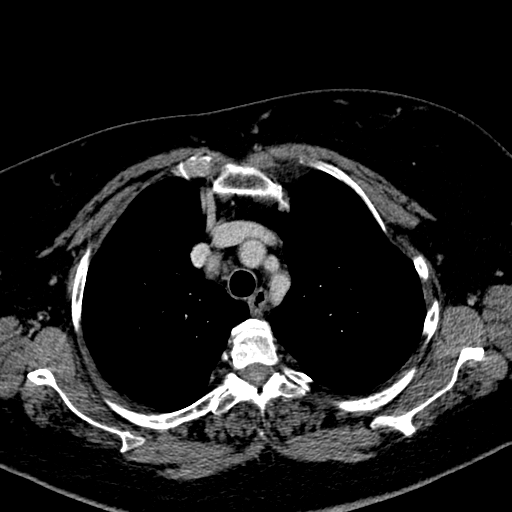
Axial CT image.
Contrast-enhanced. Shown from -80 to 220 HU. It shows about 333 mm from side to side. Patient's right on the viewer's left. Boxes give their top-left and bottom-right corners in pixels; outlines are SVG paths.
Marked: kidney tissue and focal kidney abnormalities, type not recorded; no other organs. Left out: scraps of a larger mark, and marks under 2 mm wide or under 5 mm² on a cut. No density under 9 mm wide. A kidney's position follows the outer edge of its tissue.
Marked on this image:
The slice lies above the level of the kidneys, by about 20 cm; no kidney tissue is cut.